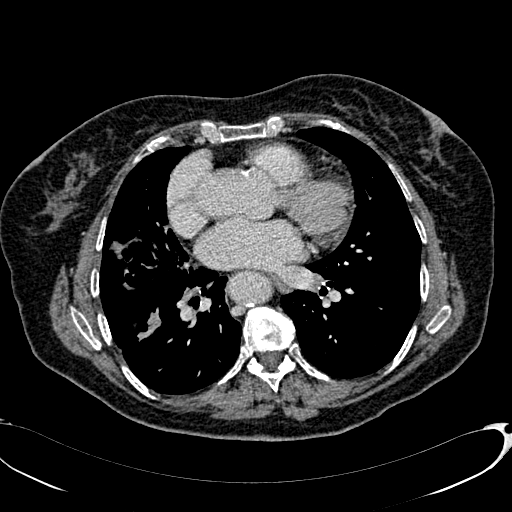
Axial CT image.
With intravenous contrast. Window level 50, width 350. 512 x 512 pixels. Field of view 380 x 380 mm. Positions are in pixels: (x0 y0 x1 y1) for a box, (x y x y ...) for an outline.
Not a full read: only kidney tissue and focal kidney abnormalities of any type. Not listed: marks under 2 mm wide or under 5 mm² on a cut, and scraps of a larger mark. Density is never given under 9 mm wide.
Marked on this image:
This slice is roughly 12 cm above the level of the kidneys and shows no kidney.